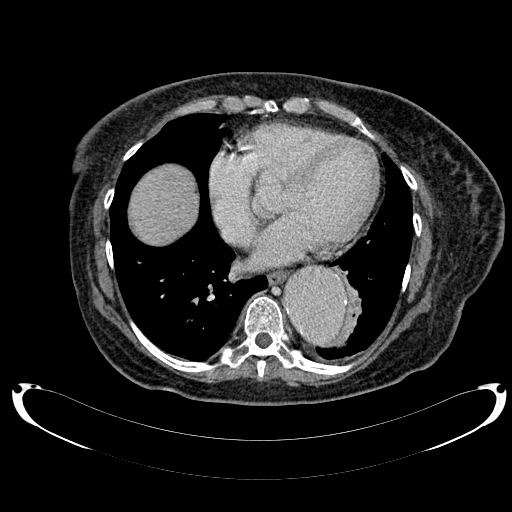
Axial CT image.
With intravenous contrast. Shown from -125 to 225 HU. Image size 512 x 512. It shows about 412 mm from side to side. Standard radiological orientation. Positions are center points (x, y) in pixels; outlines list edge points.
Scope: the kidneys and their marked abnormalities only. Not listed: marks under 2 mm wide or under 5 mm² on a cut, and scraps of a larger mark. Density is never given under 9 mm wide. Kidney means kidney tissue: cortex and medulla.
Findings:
No kidney is on this slice, which lies about 9 cm above the level of the kidneys.